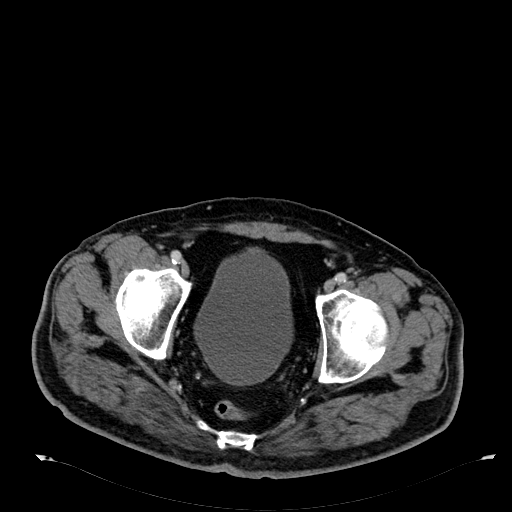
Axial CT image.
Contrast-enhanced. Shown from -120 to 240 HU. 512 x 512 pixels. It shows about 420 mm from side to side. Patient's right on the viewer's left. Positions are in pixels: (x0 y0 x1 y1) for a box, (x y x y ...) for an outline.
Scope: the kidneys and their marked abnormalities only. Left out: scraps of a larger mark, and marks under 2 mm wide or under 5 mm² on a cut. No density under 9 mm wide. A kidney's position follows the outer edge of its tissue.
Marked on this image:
The slice lies below the level of the kidneys, by about 17 cm; no kidney tissue is cut.